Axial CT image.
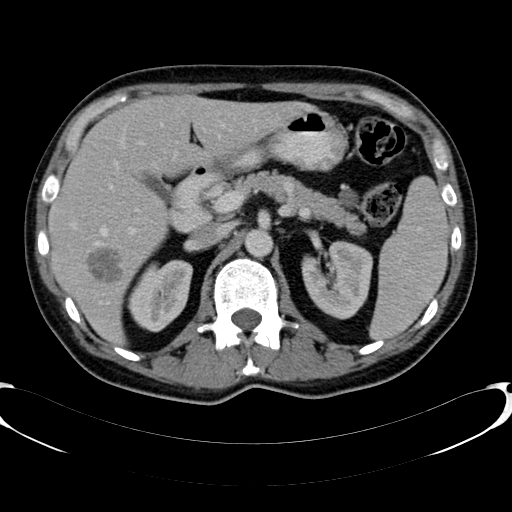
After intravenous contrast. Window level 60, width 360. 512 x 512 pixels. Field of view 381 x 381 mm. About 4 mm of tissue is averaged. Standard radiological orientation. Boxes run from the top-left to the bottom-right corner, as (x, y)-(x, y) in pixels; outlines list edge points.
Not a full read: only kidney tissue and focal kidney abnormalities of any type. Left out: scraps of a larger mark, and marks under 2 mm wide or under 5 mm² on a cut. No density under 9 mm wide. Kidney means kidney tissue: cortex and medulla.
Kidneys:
Right kidney (128, 259)-(195, 334), cut through its upper pole. Left kidney (300, 240)-(375, 320), cut through its interpolar region.
No abnormality is recorded in either kidney on this cut.